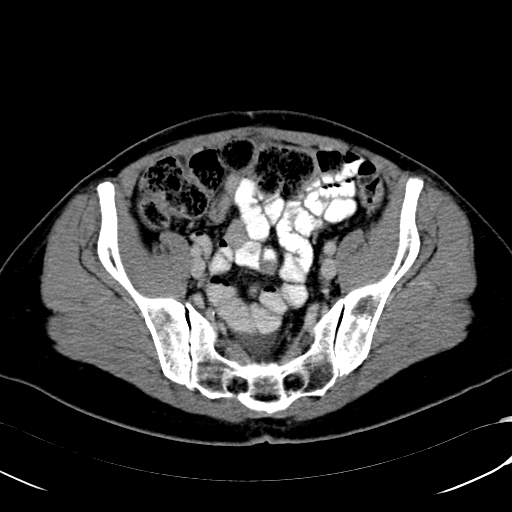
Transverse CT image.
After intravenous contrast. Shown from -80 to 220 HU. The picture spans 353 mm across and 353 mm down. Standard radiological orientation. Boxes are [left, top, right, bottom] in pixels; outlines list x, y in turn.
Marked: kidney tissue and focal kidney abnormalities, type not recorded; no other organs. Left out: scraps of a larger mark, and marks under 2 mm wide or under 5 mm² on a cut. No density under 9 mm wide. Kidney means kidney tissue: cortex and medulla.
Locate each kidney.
The slice lies below the level of the kidneys, by about 9 cm; no kidney tissue is cut.
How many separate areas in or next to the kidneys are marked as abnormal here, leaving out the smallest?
None.